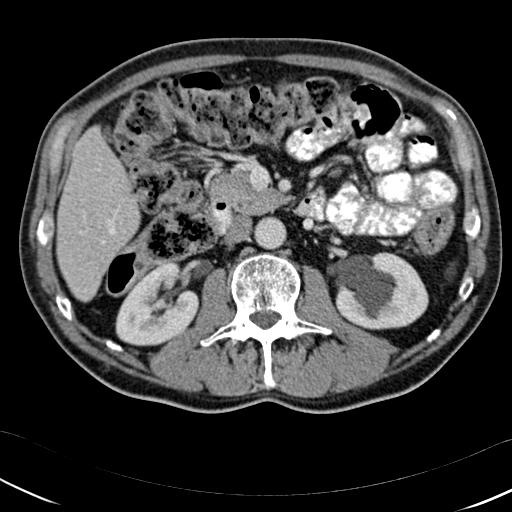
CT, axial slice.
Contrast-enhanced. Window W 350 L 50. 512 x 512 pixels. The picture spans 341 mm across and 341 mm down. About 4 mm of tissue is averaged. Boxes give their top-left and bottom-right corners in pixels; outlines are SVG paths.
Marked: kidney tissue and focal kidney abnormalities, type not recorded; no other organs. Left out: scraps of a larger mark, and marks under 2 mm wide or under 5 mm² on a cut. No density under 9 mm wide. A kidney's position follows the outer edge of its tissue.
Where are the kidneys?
The right renal parenchyma is at x1=114 y1=261 x2=200 y2=347; the slice crosses its middle third. Left kidney tissue: x1=334 y1=250 x2=431 y2=330, cut through its middle third.
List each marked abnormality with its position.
No lesion is recorded in the right kidney on this cut.